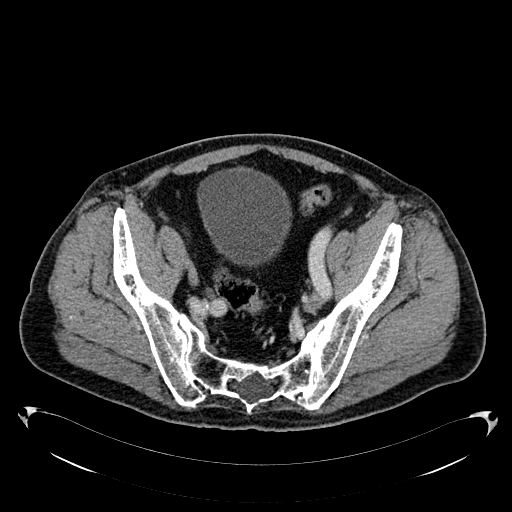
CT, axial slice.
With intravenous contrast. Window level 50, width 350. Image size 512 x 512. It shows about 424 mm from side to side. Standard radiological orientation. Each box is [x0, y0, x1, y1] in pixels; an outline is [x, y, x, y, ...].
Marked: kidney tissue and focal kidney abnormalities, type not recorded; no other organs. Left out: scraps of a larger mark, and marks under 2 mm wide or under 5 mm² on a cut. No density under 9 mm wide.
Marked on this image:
The slice lies below the level of the kidney, by roughly 11 cm; no kidney tissue is cut.